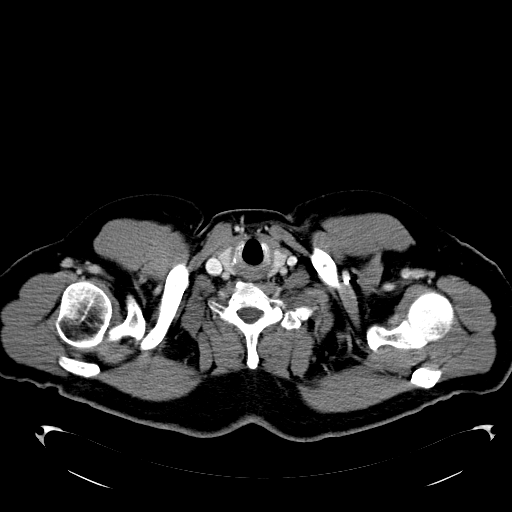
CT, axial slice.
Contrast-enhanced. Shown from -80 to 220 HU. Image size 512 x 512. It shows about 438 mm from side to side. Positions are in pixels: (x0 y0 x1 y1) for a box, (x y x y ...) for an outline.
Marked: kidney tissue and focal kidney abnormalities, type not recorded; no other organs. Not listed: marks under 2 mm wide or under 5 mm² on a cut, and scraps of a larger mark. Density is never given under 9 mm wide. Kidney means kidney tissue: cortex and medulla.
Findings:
The slice lies above the level of the kidneys, by roughly 29 cm; no kidney tissue is cut.